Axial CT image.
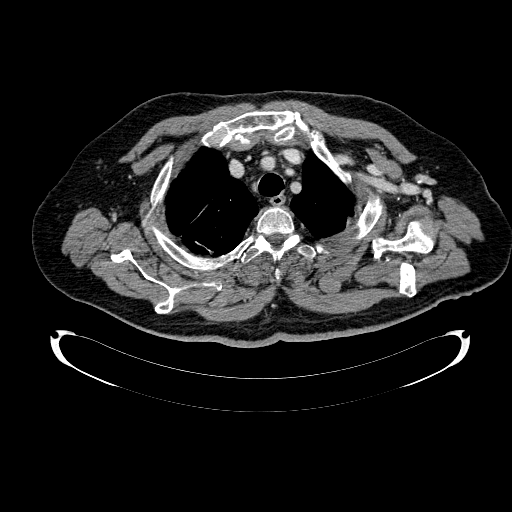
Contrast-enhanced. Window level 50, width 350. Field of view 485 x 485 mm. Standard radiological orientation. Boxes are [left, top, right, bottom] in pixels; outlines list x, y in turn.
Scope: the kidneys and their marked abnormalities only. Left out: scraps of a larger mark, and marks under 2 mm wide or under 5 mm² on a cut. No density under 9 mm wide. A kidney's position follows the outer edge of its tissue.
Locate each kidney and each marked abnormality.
This slice is about 24 cm above the level of the kidneys and shows no kidney.